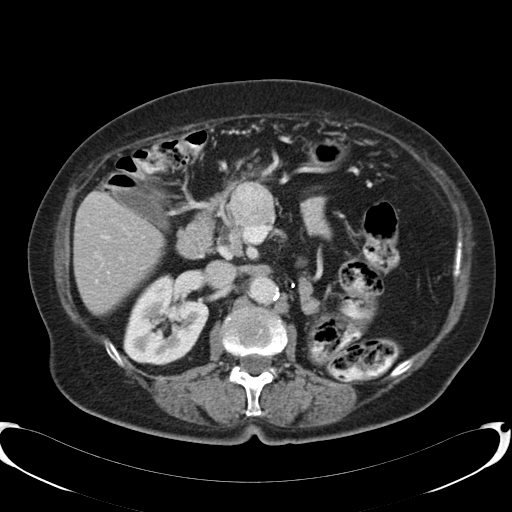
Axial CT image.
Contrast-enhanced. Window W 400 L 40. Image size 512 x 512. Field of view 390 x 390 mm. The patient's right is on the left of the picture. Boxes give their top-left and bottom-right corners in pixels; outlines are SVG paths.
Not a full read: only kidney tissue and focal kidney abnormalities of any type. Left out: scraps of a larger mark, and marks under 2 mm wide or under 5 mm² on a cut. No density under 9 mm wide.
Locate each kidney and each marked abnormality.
Right kidney tissue: x1=123 y1=275 x2=211 y2=366. There is no left kidney.